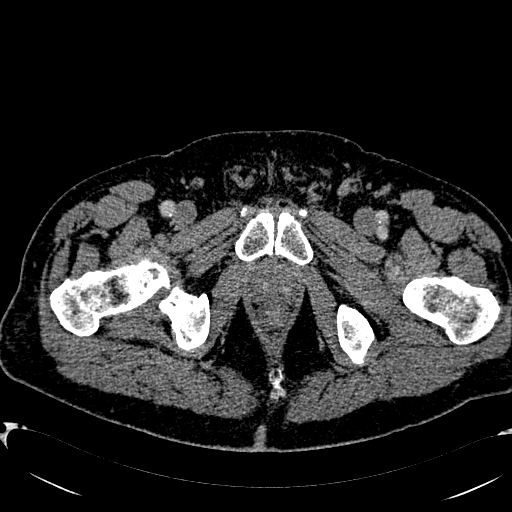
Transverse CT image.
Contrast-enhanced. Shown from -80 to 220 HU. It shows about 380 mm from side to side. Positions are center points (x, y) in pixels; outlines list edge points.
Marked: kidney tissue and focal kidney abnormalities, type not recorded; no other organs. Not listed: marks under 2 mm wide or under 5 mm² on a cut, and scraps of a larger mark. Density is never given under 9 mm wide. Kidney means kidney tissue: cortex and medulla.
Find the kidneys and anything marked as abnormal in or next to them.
The slice lies below the level of the kidney, by about 21 cm; no kidney tissue is cut.